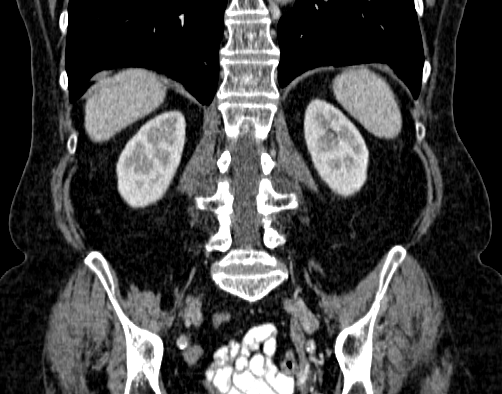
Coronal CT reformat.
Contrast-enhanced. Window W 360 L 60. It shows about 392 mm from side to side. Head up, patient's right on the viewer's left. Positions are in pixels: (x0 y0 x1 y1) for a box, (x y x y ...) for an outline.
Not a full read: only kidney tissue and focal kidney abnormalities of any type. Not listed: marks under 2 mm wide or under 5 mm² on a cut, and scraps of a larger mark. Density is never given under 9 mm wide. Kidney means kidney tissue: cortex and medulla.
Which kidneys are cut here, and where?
Right kidney (114 107 187 209). Left kidney tissue: (302 96 370 198).
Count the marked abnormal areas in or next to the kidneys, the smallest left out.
None to list on this cut.
No focal abnormality is marked in the left kidney on this image.